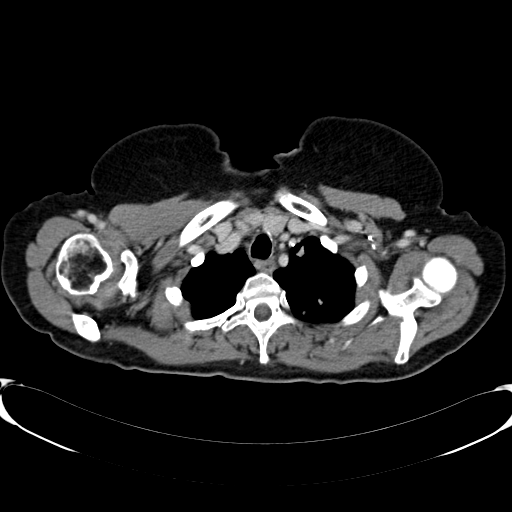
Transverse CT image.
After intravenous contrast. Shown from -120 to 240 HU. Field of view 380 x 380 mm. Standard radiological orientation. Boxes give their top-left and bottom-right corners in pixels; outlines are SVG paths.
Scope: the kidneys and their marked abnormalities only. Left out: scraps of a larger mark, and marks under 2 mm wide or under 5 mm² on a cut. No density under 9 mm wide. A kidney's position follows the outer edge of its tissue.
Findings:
No kidney is on this slice, which lies roughly 18 cm above the level of the kidneys.